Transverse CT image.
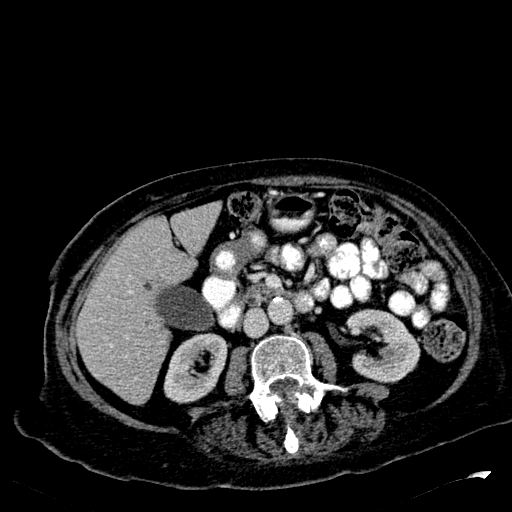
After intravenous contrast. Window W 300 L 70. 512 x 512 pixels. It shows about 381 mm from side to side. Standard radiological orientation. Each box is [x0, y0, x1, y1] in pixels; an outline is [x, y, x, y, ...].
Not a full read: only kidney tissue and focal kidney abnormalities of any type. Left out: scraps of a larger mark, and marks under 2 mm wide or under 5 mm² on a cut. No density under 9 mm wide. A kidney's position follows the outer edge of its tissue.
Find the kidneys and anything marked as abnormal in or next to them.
Right kidney tissue: [162, 331, 229, 405]. The left renal parenchyma is at [345, 308, 422, 385]; the slice crosses its mid portion.
No focal abnormality is marked in either kidney on this image.